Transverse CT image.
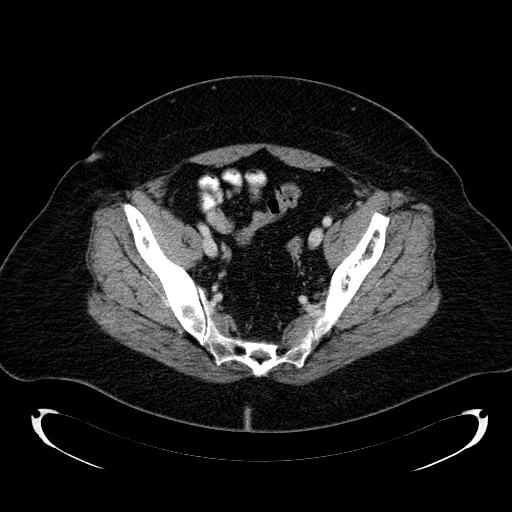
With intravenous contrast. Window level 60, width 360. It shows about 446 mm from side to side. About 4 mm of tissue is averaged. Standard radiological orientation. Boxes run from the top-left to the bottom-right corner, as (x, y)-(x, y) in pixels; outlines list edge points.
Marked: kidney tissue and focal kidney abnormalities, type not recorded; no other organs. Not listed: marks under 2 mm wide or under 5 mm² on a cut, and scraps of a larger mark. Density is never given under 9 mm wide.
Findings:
No kidney is on this slice, which lies about 10 cm below the level of the kidneys.